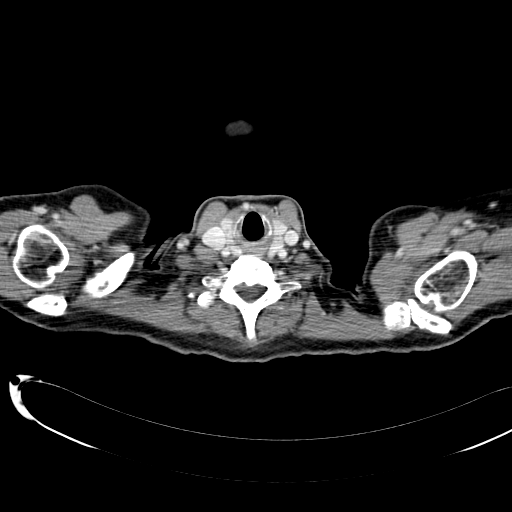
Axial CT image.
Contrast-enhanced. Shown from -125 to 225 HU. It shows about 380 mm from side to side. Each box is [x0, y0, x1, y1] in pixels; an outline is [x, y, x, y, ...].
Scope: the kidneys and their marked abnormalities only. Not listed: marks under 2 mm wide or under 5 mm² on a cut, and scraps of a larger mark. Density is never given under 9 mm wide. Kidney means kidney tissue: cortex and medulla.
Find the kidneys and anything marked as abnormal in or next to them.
The slice lies above the level of the kidneys, by about 27 cm; no kidney tissue is cut.